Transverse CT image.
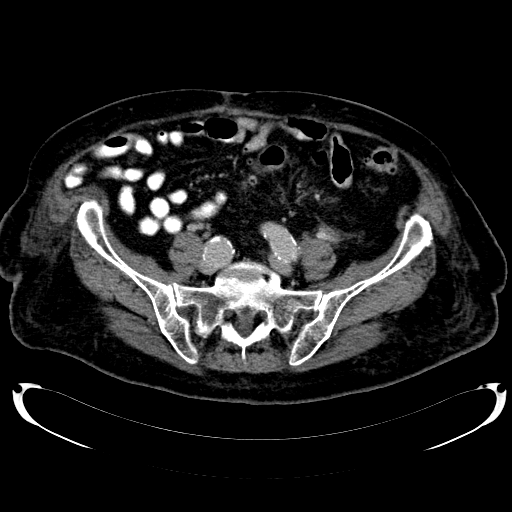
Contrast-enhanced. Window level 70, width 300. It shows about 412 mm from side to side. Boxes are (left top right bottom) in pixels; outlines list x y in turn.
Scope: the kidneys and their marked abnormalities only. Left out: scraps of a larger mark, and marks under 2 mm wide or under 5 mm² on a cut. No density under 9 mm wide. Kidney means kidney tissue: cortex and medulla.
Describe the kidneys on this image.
This slice is about 6 cm below the level of the kidneys and shows no kidney.